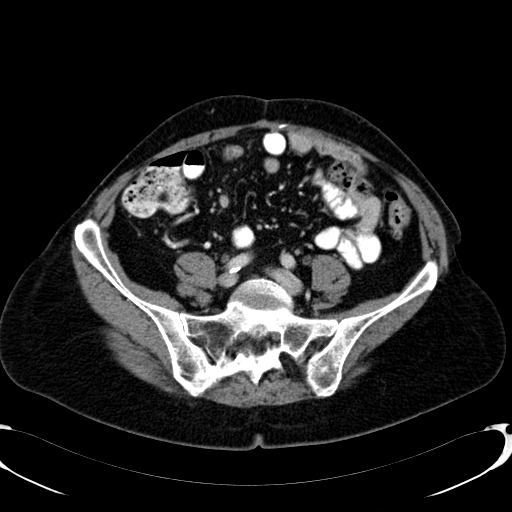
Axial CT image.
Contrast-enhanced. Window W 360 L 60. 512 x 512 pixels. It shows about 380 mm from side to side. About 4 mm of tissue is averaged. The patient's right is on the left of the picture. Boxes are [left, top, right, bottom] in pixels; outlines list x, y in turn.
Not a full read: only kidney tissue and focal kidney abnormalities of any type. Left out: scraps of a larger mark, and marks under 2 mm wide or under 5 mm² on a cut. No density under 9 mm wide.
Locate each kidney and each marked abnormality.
No kidney is on this slice, which lies roughly 5 cm below the level of the kidneys.